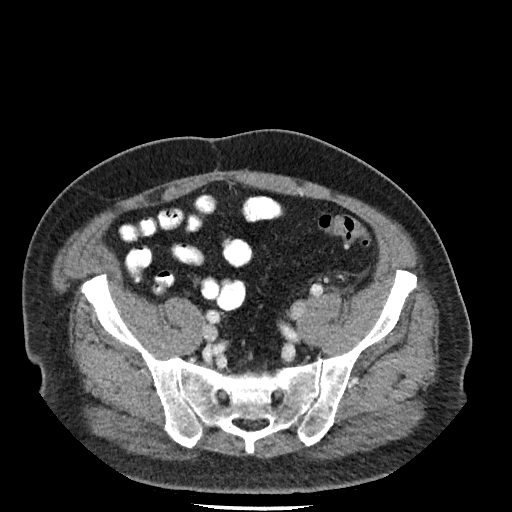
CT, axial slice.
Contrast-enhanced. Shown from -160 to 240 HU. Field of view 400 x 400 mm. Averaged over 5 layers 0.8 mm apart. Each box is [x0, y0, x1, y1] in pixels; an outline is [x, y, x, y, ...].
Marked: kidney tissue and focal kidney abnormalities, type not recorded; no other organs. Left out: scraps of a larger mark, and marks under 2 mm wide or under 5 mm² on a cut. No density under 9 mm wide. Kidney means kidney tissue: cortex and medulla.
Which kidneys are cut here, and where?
This slice is roughly 8 cm below the level of the kidney and shows no kidney.
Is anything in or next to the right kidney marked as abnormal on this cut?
No.
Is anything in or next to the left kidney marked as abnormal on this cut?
No.